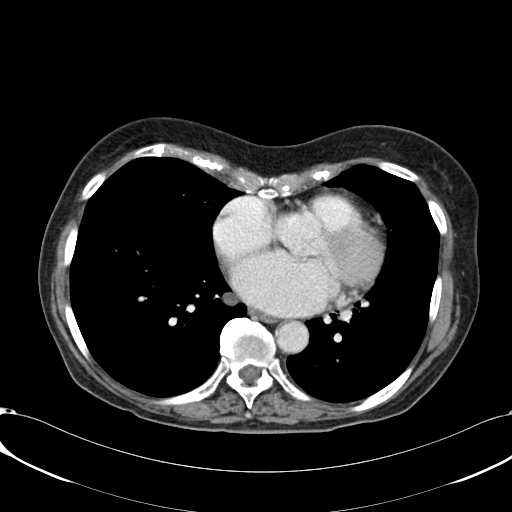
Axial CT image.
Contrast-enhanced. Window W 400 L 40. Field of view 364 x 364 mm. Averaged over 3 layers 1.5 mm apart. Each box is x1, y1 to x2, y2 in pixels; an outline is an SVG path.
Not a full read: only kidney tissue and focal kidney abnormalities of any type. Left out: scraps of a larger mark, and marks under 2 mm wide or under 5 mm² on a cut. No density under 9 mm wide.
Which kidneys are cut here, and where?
The slice lies above the level of the kidneys, by roughly 12 cm; no kidney tissue is cut.
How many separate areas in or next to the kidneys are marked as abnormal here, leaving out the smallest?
None.